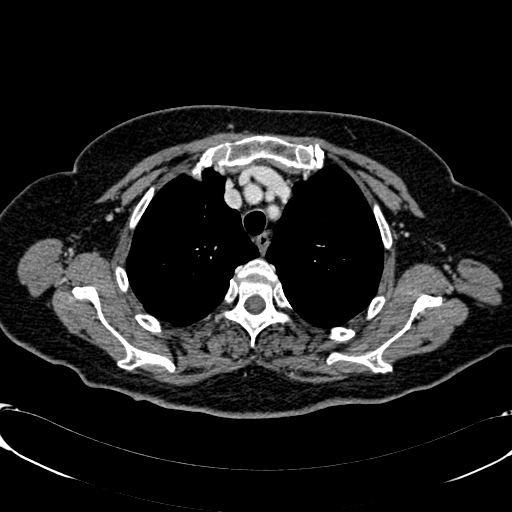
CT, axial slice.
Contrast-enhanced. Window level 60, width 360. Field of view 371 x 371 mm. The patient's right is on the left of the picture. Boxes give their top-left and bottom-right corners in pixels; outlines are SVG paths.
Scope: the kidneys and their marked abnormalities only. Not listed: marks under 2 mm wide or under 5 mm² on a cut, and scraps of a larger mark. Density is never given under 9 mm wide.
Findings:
The slice lies above the level of the kidneys, by roughly 19 cm; no kidney tissue is cut.